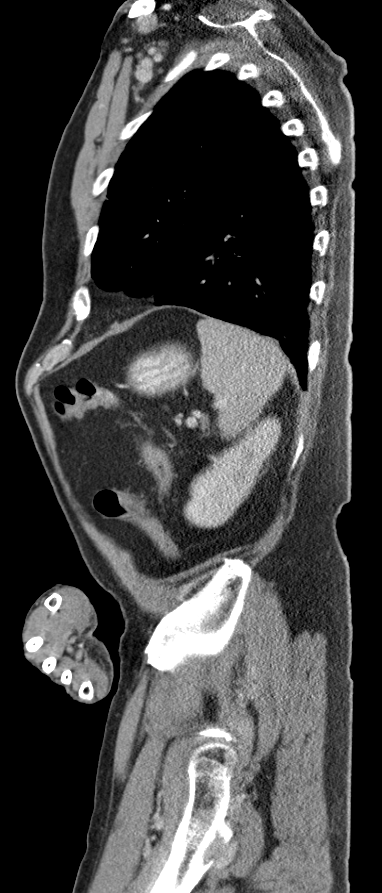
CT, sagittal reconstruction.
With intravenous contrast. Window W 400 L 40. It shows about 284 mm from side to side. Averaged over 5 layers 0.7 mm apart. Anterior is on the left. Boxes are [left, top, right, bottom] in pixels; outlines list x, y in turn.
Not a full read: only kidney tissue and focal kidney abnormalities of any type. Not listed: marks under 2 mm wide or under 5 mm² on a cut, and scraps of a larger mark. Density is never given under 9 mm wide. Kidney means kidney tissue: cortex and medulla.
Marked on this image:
The left renal parenchyma is at [183, 417, 282, 530].
No focal abnormality is marked in the left kidney on this image.